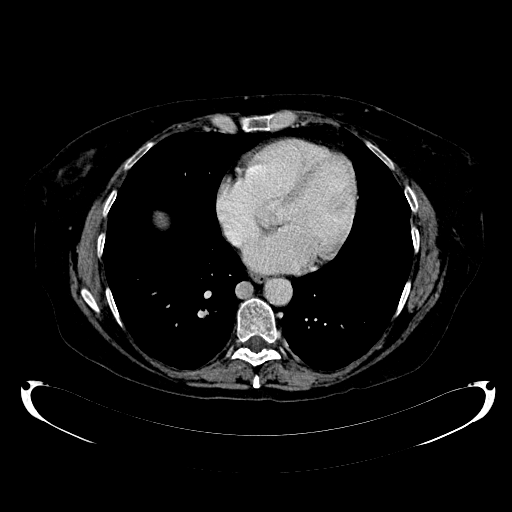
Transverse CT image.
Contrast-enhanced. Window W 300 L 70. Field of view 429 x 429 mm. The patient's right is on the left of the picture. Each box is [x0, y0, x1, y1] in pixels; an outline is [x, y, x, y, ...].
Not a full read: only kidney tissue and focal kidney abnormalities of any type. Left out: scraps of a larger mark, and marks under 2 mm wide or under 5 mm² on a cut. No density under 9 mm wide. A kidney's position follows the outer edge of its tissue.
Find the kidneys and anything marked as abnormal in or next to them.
The slice lies above the level of the kidney, by roughly 9 cm; no kidney tissue is cut.